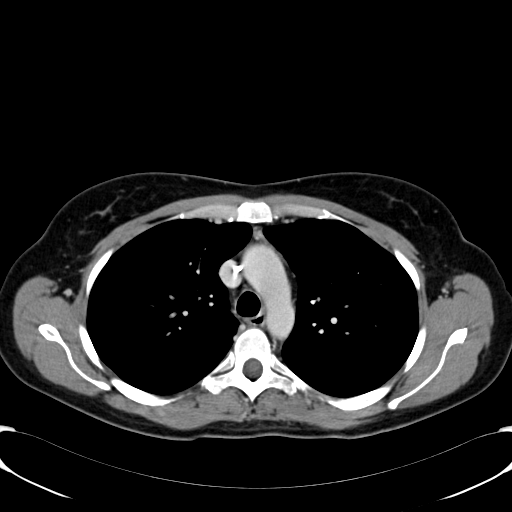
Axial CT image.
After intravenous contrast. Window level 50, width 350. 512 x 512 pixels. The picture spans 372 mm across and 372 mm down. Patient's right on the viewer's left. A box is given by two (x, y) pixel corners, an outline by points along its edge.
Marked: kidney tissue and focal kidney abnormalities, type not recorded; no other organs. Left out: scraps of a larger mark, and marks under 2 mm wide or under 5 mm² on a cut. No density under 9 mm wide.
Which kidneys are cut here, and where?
The slice lies above the level of the kidneys, by roughly 15 cm; no kidney tissue is cut.
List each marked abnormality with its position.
None.